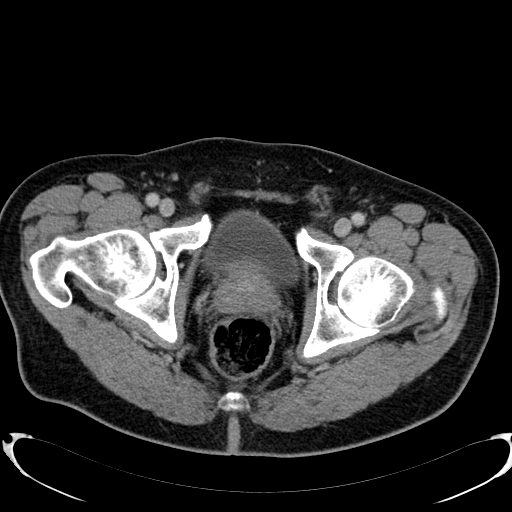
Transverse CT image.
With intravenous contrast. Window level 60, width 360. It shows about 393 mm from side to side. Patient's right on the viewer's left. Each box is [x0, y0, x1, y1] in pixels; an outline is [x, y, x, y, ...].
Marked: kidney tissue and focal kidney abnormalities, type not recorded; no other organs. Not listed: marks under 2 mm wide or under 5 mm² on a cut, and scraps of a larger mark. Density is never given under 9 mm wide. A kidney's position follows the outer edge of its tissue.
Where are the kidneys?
No kidney is on this slice, which lies about 18 cm below the level of the kidneys.
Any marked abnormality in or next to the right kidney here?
No.
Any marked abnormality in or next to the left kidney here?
No.